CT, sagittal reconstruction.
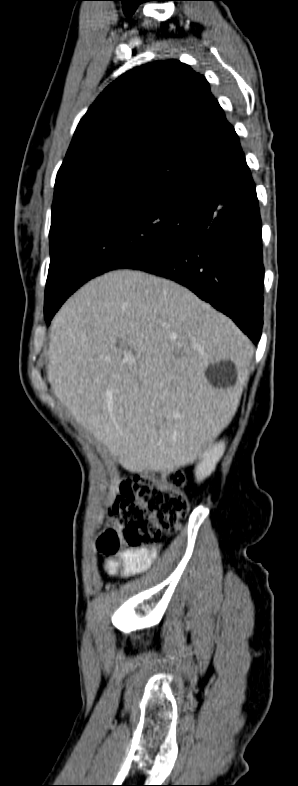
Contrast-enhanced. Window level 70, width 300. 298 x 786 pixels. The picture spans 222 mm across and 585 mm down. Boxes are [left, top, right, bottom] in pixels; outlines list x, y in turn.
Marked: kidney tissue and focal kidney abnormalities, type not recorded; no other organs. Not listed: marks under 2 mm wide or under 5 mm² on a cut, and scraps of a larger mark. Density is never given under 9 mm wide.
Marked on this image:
Right kidney tissue: outline [220, 441, 224, 442, 226, 444, 226, 447, 223, 455, 217, 463, 215, 469, 204, 480, 201, 482, 196, 482, 195, 481, 197, 478, 197, 477, 195, 475, 196, 466, 202, 460, 202, 458, 205, 456, 206, 450, 210, 449, 212, 445].
The right kidney shows no marked abnormality here.